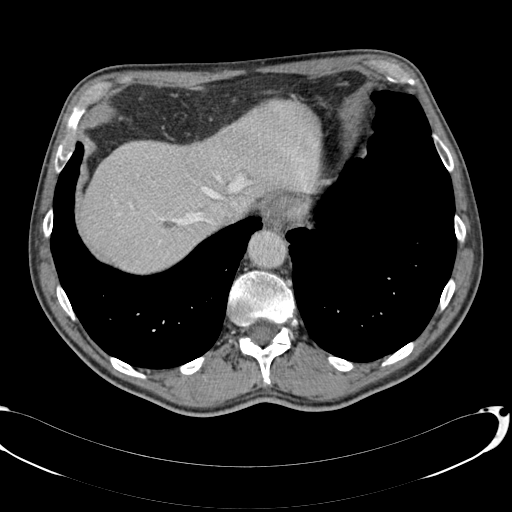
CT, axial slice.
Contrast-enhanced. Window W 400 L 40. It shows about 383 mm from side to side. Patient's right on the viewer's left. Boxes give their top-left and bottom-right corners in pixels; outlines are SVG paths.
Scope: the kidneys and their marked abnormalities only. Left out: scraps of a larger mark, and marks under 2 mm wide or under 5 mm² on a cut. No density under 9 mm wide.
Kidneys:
No kidney is on this slice, which lies about 4 cm above the level of the kidneys.